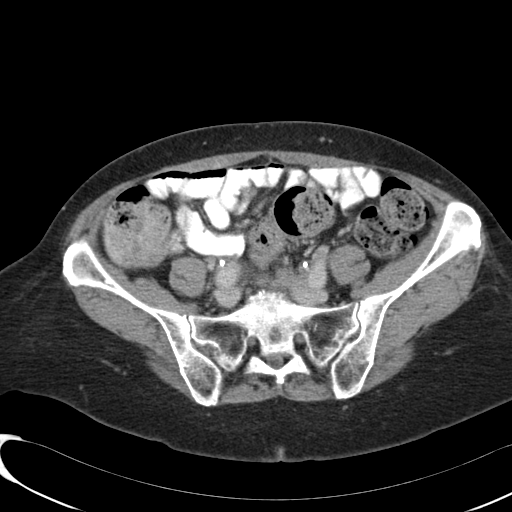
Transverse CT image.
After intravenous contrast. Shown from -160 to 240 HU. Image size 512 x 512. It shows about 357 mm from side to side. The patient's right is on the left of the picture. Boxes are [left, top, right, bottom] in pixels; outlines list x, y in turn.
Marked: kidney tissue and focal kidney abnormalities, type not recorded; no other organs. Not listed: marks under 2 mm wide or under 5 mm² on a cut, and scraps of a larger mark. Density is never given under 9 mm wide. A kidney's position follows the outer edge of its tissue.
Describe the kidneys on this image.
This slice is about 7 cm below the level of the kidneys and shows no kidney.